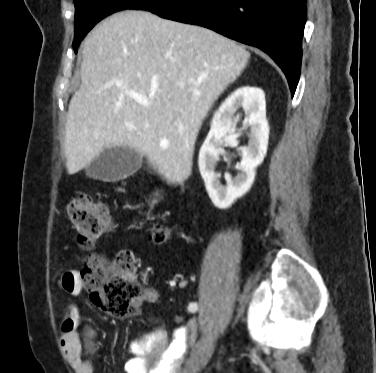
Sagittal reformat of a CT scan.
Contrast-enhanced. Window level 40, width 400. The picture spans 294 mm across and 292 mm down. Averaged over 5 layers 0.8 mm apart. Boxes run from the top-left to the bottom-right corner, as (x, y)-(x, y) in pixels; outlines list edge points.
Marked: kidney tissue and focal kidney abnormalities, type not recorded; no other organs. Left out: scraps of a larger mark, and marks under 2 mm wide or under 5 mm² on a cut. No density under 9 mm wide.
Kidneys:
Right kidney tissue: outline (242, 86) (257, 87) (260, 88) (264, 93) (265, 111) (269, 124) (268, 148) (264, 159) (256, 170) (255, 177) (251, 187) (229, 209) (219, 209) (212, 202) (200, 170) (200, 147) (210, 132) (211, 124) (218, 108) (233, 92).
The right kidney shows no marked focal lesion here.